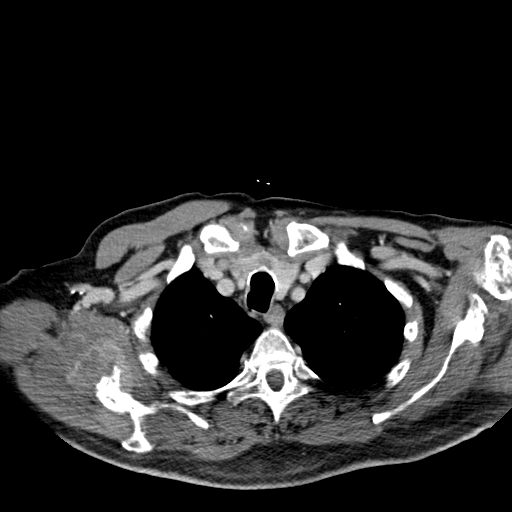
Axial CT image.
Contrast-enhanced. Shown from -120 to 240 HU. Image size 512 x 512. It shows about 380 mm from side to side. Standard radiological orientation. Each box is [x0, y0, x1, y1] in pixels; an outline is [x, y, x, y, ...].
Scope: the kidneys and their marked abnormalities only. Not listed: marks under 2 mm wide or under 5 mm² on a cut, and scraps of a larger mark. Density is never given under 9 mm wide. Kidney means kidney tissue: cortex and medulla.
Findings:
This slice is roughly 24 cm above the level of the kidney and shows no kidney.